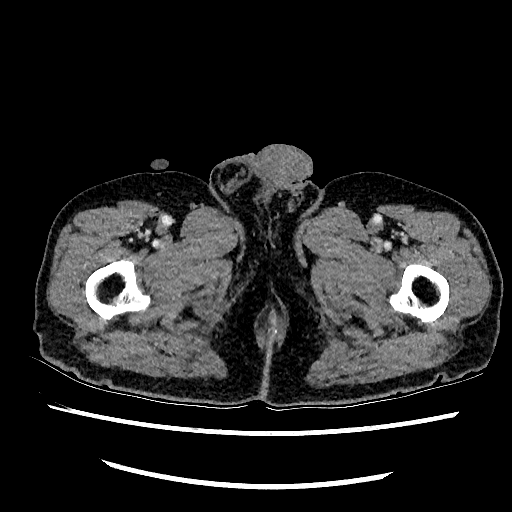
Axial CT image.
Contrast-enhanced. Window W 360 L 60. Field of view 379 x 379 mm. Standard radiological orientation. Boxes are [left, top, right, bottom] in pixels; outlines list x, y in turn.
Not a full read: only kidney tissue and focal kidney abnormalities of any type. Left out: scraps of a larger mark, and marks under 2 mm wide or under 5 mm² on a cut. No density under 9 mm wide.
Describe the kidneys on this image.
No kidney is on this slice, which lies about 26 cm below the level of the kidneys.